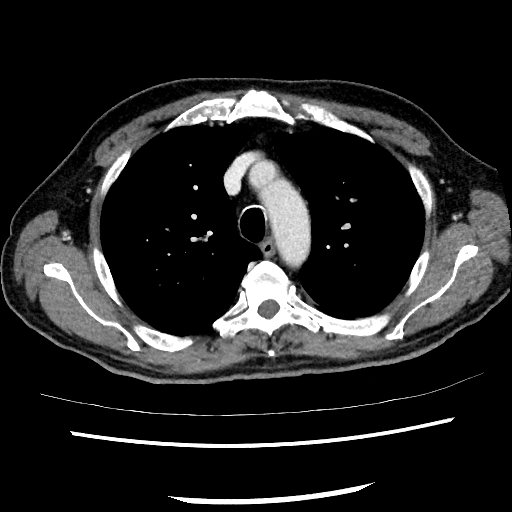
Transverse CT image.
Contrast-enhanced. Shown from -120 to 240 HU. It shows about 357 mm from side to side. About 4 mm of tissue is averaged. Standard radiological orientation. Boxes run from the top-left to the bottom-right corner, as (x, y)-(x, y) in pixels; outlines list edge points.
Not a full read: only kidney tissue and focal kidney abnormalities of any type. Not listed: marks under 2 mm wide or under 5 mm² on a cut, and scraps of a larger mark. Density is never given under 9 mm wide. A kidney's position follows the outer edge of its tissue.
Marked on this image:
This slice is roughly 18 cm above the level of the kidneys and shows no kidney.